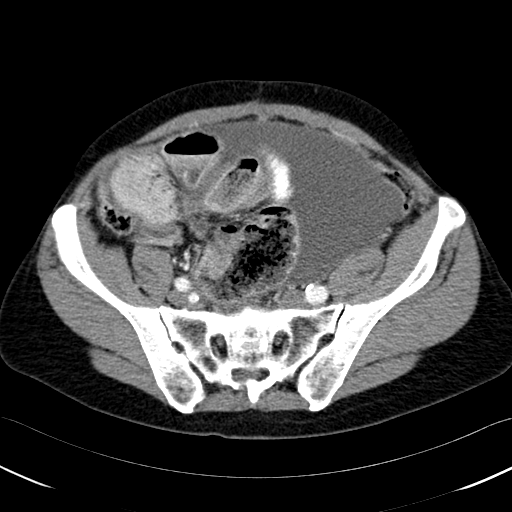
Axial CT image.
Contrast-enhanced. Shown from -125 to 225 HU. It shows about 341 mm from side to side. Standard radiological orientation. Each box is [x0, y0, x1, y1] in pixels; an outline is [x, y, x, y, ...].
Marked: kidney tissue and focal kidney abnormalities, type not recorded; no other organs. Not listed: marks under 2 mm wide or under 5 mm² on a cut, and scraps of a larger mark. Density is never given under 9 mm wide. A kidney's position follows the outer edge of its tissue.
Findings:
No kidney is on this slice, which lies about 10 cm below the level of the kidneys.